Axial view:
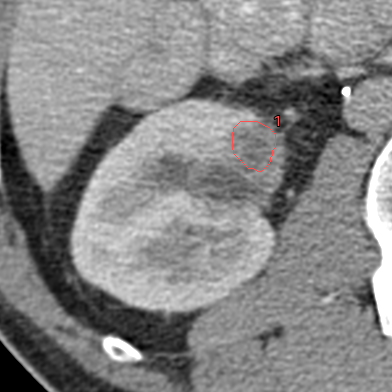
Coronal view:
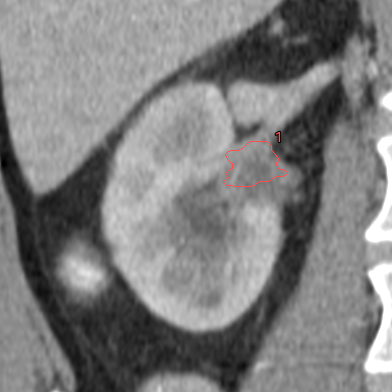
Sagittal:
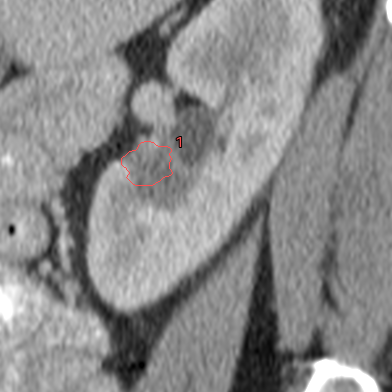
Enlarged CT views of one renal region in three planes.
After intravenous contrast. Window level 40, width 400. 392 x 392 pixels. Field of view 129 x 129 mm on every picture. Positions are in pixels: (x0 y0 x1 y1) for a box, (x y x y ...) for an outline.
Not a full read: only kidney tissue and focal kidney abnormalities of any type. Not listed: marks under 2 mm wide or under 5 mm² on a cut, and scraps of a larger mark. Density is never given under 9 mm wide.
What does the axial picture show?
Right kidney tissue: in two parts, outline (185 102 221 102 229 107 242 107 244 109 260 112 263 115 266 121 265 127 257 123 241 123 235 129 235 153 246 167 244 169 240 167 226 167 221 170 218 175 213 175 208 180 208 188 204 195 210 204 218 204 220 206 222 204 234 204 238 207 247 201 260 204 261 213 266 218 271 228 271 233 274 236 274 248 273 250 270 247 269 248 266 261 241 288 236 288 218 301 210 301 206 304 202 304 199 309 192 309 184 314 159 314 146 309 138 309 136 304 120 301 107 291 98 290 94 283 90 282 77 271 74 255 69 247 72 243 72 231 77 218 77 207 82 195 87 192 88 183 98 163 104 159 141 120 146 120 151 112) and outline (275 135 279 135 286 149 284 155 284 169 282 171 282 182 276 188 273 188 271 193 267 193 264 188 259 188 257 186 251 185 248 182 248 178 250 176 246 168 254 167 258 170 261 170 268 163 269 157 271 155 271 150 274 147); the slice crosses its middle third.
1. The right kidney has a focal lesion of 17 mm, anteromedial part, average density 35 HU, darker than the nearby kidney tissue (about 80 HU).
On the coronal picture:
Right kidney tissue: outline (193 80 212 84 224 97 224 108 229 114 234 132 234 145 237 150 228 155 230 160 234 163 234 169 228 173 230 179 225 182 228 184 254 184 259 180 267 180 274 175 286 175 287 177 287 192 282 209 282 234 276 261 271 266 265 286 259 297 253 301 241 318 223 331 180 331 173 326 169 326 162 318 155 316 138 298 130 283 119 271 106 238 108 186 114 163 114 154 119 143 140 113 156 96 178 84).
1. Focal lesion of the right kidney, medial part, 20 mm.
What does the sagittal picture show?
Right kidney tissue: outline (213 0 318 0 321 33 319 51 312 72 311 83 305 96 297 126 287 147 281 153 274 171 258 189 242 216 222 238 215 250 207 254 191 271 185 273 160 298 138 309 130 311 116 309 95 288 88 269 89 220 96 204 101 178 112 162 121 161 131 172 128 177 136 184 151 184 171 173 168 169 169 161 175 159 188 166 197 167 203 162 207 153 220 146 224 142 218 137 214 118 205 110 200 100 184 90 177 88 170 82 167 74 167 57 170 49 176 43 185 27 191 24 195 17).
1. 16 mm focal lesion of the right kidney, anterior part.
The focal lesion at (232 121 276 172) (axial), (223 141 288 187) (coronal) and (121 141 173 186) (sagittal) is one and the same: right kidney, anteromedial part, at the junction of the lower third and middle third, transverse 20 mm, AP 16 mm, craniocaudal 14 mm.